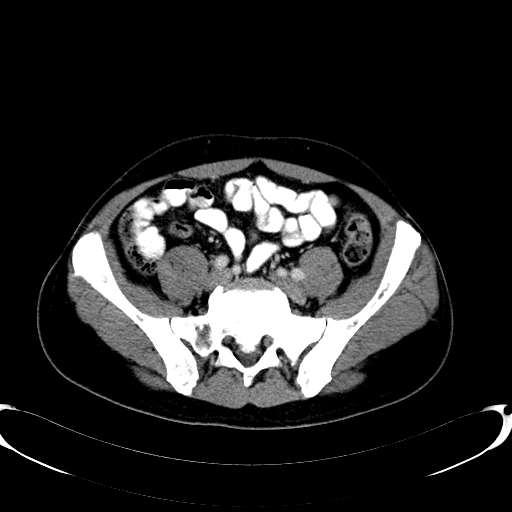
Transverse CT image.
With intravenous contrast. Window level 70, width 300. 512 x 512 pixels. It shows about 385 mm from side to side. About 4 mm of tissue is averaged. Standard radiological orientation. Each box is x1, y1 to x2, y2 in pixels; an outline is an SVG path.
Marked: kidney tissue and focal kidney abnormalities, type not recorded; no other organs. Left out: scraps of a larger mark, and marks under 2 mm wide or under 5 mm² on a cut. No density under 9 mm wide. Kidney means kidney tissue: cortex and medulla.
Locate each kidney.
This slice is roughly 6 cm below the level of the kidneys and shows no kidney.
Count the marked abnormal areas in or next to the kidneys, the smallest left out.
None.